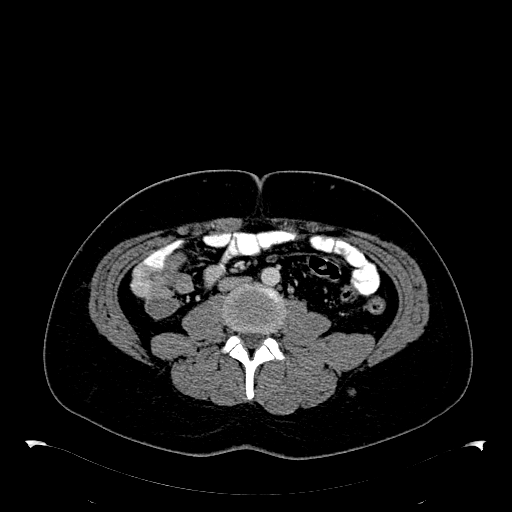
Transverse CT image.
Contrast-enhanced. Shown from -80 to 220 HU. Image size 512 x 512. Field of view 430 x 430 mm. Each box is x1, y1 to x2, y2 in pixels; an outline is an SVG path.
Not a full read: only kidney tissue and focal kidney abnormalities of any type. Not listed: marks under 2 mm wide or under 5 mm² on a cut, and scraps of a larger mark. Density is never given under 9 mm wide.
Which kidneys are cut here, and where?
This slice is less than 3 cm below the level of the kidneys and shows no kidney.
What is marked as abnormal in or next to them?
None.